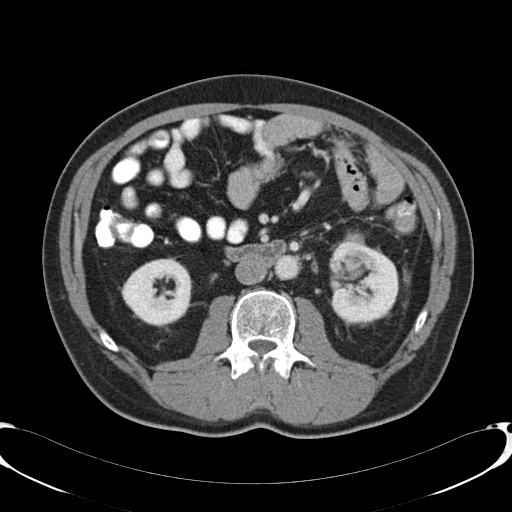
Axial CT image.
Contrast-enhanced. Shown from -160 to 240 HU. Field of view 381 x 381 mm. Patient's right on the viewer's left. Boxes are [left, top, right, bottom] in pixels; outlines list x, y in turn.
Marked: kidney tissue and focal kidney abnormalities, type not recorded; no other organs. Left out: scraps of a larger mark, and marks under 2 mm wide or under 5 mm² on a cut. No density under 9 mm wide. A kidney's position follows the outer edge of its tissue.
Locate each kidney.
Right kidney [121, 257, 193, 327]; the slice crosses its lower pole. Left kidney tissue: in two parts, outline [346, 242, 348, 242, 349, 245, 347, 259, 340, 264, 340, 270, 341, 271, 338, 276, 331, 270, 329, 263, 332, 258, 333, 251, 339, 245] and outline [362, 246, 367, 246, 371, 249, 379, 251, 385, 257, 390, 259, 398, 273, 398, 289, 394, 304, 384, 316, 377, 318, 374, 321, 369, 321, 368, 323, 351, 323, 350, 321, 345, 320, 341, 317, 333, 308, 332, 298, 333, 293, 335, 292, 331, 288, 331, 283, 336, 282, 342, 288, 351, 290, 357, 294, 358, 293, 358, 283, 371, 273, 371, 272, 363, 264, 366, 254, 361, 250].
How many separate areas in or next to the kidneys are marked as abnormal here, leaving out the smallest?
One.
- The left kidney has an abnormality of 31 x 19 mm, anterior part, at [342, 230, 367, 274]; mean about 90 HU, hypodense to the adjacent parenchyma (130 HU).
No abnormality is recorded in the right kidney on this cut.